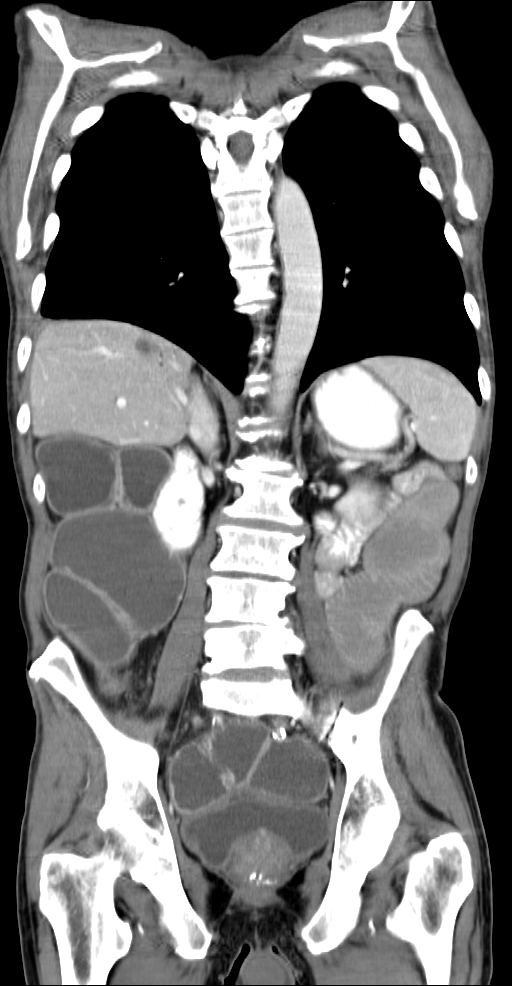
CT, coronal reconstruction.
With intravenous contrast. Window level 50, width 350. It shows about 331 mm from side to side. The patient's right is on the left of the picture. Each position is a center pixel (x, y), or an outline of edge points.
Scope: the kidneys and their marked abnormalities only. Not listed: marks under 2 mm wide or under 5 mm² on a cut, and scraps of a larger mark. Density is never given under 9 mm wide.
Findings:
No right kidney on this image. Left kidney tissue: outline (359, 484) (368, 485) (373, 493) (372, 510) (366, 511) (359, 515) (343, 515) (338, 512) (337, 503) (351, 490) (354, 485).
No focal abnormality is marked in the left kidney on this image.